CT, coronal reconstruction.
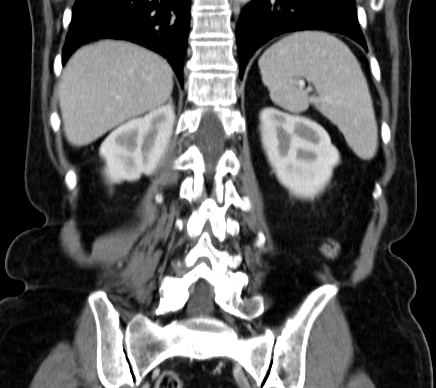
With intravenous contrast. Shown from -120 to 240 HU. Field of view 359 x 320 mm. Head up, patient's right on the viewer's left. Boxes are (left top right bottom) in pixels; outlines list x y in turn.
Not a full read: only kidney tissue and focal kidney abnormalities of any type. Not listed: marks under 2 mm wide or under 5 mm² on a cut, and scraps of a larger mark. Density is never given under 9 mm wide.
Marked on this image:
The right renal parenchyma is at (98 102 177 189). Left kidney (258 105 341 200).
No focal abnormality is recorded in either kidney on this cut.